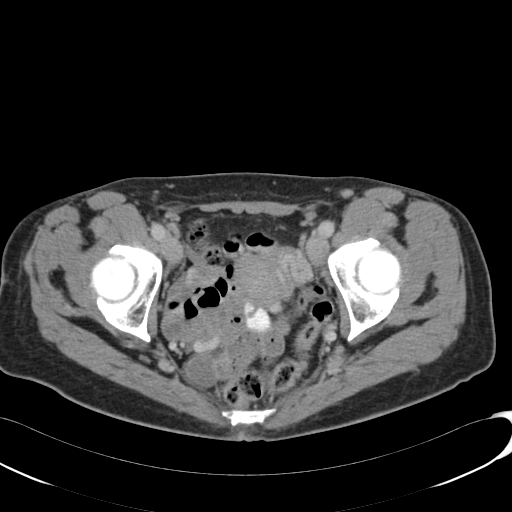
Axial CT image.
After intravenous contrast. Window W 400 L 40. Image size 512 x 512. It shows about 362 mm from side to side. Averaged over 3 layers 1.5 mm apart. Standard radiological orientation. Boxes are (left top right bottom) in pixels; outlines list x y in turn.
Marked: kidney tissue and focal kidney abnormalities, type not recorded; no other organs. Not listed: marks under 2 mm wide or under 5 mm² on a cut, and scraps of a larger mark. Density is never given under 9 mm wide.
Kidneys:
The slice lies below the level of the kidneys, by roughly 17 cm; no kidney tissue is cut.